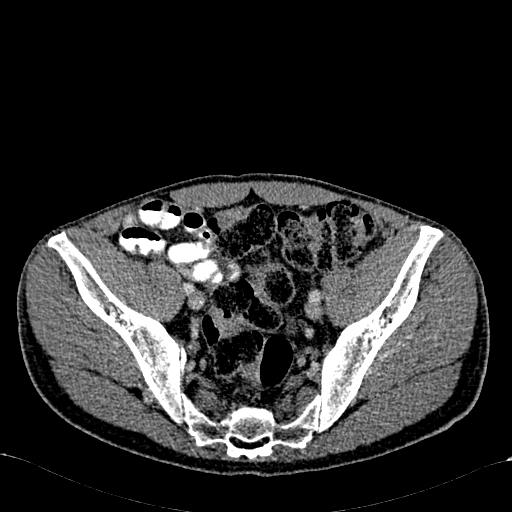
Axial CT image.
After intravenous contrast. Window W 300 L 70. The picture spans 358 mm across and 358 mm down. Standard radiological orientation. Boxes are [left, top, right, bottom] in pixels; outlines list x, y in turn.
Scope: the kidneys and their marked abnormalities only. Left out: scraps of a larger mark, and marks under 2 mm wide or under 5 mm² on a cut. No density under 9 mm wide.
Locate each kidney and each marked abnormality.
No kidney is on this slice, which lies about 10 cm below the level of the kidney.